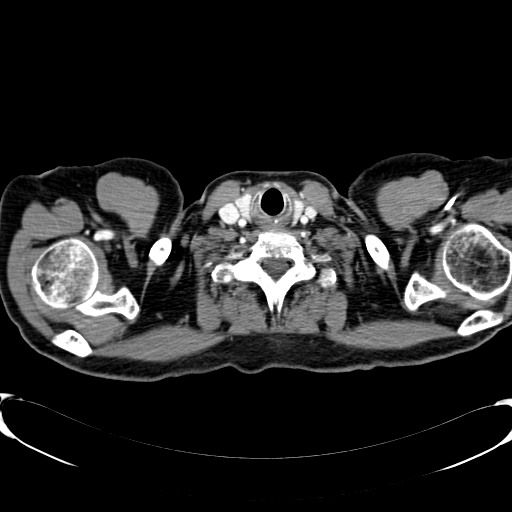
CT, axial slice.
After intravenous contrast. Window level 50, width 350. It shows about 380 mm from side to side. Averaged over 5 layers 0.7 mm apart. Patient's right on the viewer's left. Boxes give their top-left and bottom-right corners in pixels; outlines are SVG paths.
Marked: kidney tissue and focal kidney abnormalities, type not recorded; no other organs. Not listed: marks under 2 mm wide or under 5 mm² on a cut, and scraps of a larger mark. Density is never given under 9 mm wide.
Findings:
This slice is roughly 32 cm above the level of the kidneys and shows no kidney.